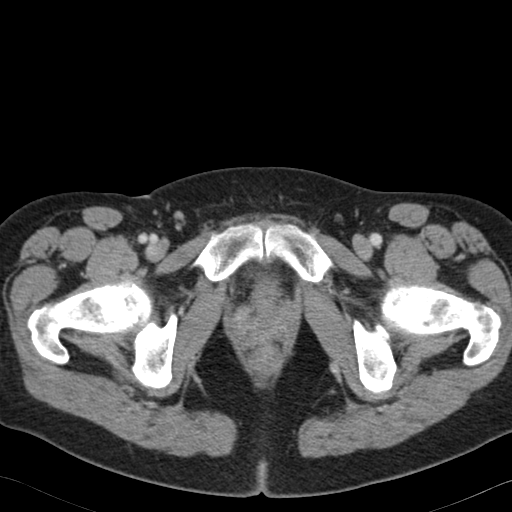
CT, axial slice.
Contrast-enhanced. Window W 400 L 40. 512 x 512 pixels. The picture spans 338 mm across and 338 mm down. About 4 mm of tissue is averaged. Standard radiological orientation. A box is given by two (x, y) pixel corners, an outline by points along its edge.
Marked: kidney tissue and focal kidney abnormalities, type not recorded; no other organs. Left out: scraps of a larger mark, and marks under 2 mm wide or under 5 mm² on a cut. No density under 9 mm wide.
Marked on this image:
The slice lies below the level of the kidneys, by roughly 18 cm; no kidney tissue is cut.